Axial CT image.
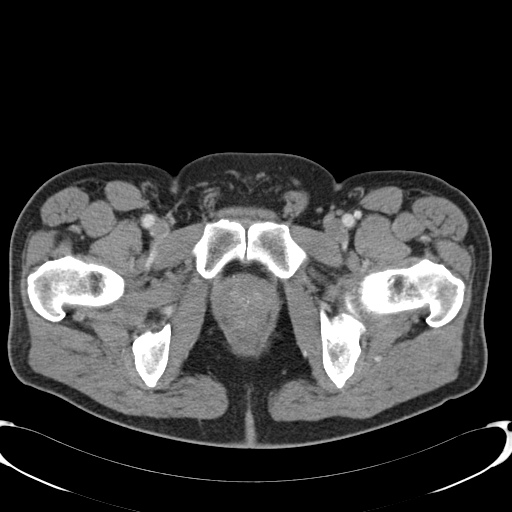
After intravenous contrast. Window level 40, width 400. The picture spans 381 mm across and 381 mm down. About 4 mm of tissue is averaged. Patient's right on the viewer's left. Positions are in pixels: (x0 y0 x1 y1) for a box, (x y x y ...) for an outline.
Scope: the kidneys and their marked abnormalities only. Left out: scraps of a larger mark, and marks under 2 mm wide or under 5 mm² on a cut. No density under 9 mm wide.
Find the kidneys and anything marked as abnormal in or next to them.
This slice is about 23 cm below the level of the kidneys and shows no kidney.